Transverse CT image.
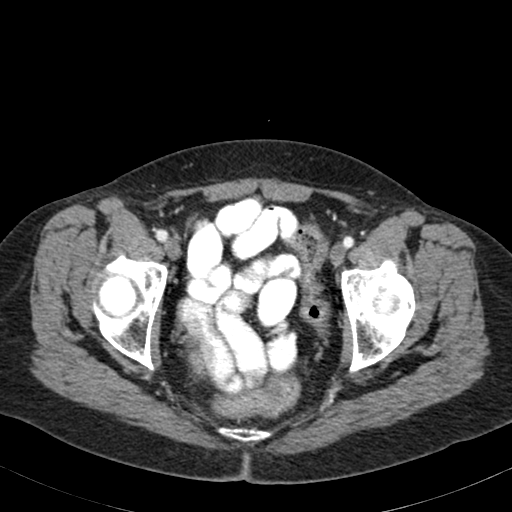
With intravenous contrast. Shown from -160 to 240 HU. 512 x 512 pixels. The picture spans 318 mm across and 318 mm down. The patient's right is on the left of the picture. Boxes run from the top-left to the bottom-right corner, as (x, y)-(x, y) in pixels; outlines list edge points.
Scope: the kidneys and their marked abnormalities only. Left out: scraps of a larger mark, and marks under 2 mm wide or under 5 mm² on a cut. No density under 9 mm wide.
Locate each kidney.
No kidney is on this slice, which lies roughly 17 cm below the level of the kidneys.
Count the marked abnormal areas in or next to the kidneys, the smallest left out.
None.